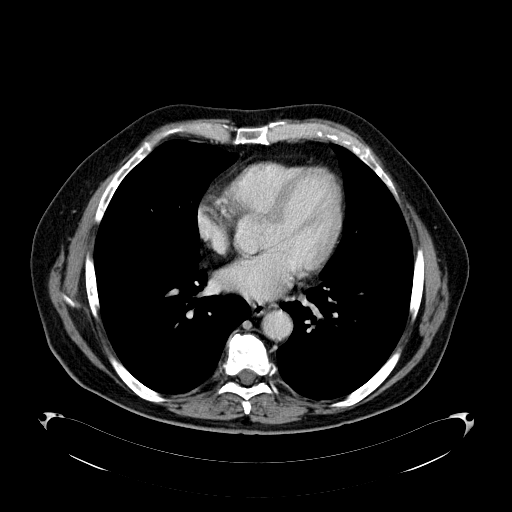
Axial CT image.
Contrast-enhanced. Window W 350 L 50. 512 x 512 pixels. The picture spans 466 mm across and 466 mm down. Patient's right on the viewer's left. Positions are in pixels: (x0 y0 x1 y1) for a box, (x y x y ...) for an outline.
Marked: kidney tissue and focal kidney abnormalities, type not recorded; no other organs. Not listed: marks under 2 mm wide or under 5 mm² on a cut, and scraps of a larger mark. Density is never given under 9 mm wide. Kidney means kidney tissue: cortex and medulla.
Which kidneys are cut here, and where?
No kidney is on this slice, which lies about 15 cm above the level of the kidneys.
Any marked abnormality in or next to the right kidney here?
No.
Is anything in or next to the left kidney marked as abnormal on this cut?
No.